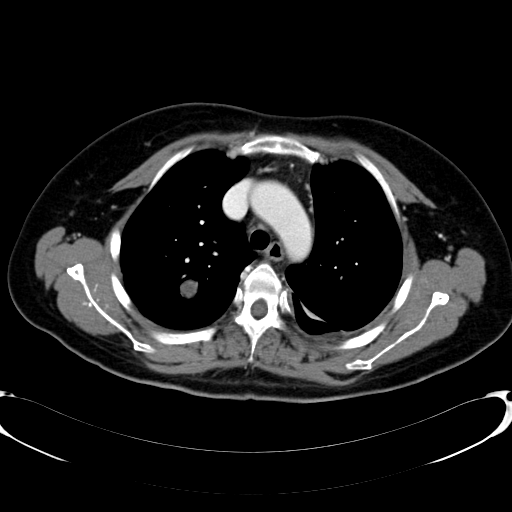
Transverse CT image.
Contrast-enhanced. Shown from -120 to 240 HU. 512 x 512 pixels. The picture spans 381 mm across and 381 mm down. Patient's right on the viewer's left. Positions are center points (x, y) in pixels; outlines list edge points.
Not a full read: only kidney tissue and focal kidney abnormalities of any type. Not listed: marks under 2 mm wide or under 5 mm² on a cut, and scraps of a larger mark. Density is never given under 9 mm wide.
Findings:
No kidney is on this slice, which lies roughly 15 cm above the level of the kidneys.